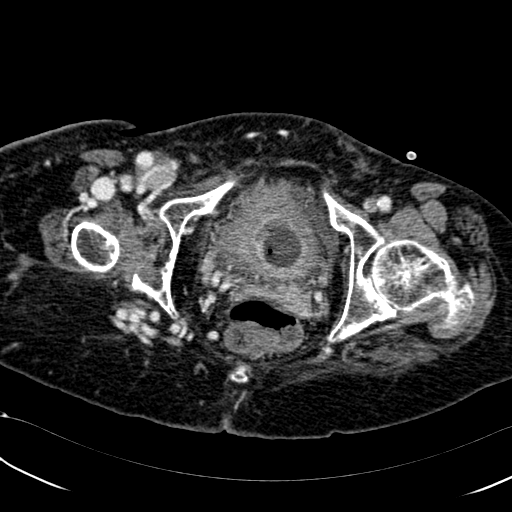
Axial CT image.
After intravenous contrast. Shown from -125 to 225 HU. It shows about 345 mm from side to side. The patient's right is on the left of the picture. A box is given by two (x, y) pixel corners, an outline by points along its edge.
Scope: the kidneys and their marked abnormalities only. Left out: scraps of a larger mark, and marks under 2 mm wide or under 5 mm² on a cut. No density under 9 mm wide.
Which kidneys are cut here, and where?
No kidney is on this slice, which lies roughly 19 cm below the level of the kidney.
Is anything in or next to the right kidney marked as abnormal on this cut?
No.
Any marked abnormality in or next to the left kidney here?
No.